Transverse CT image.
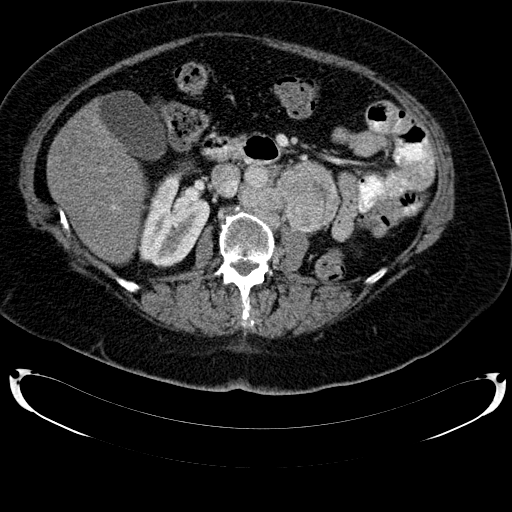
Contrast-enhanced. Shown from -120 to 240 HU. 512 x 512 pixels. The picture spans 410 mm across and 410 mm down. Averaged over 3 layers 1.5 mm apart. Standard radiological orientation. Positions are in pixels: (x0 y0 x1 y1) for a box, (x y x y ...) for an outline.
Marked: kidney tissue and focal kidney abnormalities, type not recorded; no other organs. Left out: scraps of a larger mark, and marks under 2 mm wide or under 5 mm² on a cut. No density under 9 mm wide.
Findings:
Right kidney (139 173 212 268). There is no left kidney.
No focal abnormality is marked in the right kidney on this image.